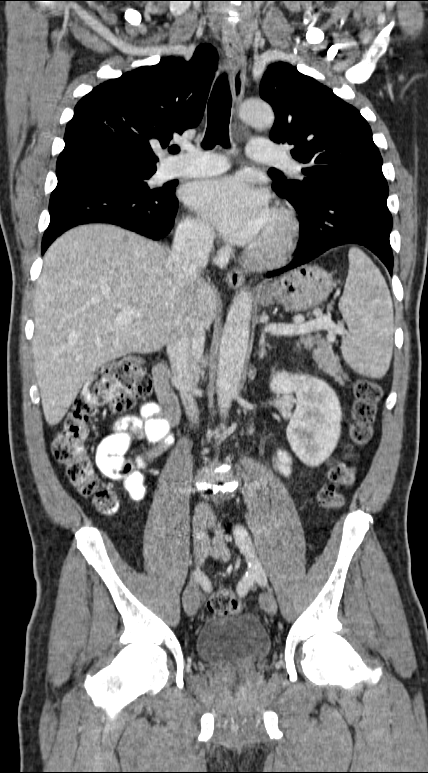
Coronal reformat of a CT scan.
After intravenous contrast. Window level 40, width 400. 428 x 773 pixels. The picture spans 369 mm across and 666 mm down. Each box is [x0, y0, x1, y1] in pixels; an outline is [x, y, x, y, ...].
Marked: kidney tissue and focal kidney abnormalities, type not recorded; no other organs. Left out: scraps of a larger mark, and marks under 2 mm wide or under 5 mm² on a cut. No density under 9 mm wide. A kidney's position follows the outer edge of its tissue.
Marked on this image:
The right kidney is not seen on this cut. Left kidney [267, 369, 344, 470].
The left kidney shows no marked lesion here.